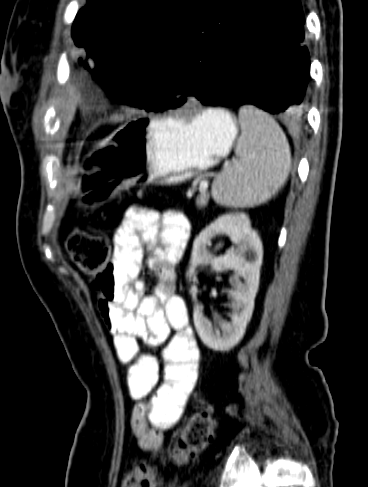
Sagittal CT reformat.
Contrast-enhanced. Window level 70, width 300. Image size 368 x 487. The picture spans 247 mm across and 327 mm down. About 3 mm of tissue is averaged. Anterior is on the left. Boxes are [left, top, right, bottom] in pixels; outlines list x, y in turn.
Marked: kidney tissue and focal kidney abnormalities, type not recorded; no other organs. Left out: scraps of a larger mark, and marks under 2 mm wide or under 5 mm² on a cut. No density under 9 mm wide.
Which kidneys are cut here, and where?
Left kidney tissue: [186, 210, 265, 355].
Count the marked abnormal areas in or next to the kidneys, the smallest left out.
Three.
- Focal lesion of the left kidney, at [202, 266, 215, 276]; seen only at its margin on this cut.
- Focal lesion of the left kidney, at [228, 206, 242, 214]; seen only at its margin on this cut.
- The left kidney has a focal lesion of 10 x 8 mm, posterior part, at [244, 247, 258, 263].